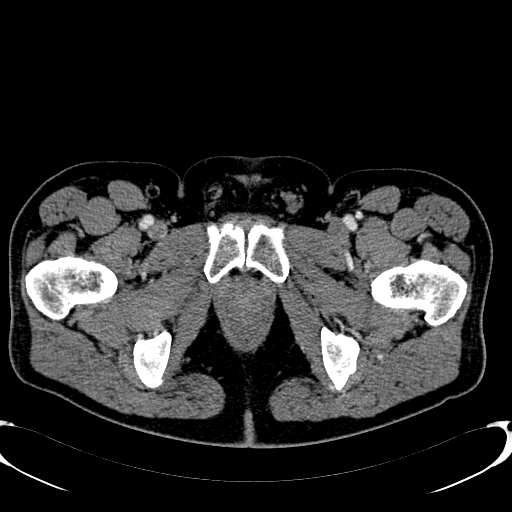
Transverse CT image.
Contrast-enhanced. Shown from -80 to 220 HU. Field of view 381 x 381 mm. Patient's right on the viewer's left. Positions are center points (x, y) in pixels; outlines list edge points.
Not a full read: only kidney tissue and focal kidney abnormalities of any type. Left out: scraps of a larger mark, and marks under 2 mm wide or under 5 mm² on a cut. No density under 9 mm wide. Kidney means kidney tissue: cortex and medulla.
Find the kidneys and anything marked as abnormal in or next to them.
The slice lies below the level of the kidneys, by about 24 cm; no kidney tissue is cut.